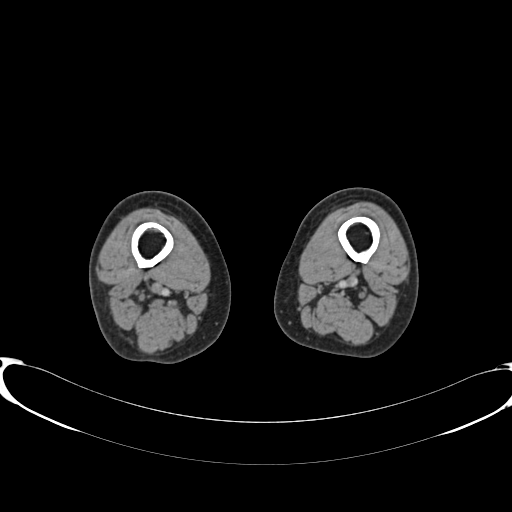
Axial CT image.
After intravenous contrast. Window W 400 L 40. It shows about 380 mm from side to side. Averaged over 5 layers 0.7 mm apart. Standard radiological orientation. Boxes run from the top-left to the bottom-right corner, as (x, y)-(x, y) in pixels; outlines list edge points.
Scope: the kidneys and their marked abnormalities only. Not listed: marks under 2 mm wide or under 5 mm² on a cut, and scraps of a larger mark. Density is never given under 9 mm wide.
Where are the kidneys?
The slice lies below the level of the kidneys, by roughly 45 cm; no kidney tissue is cut.
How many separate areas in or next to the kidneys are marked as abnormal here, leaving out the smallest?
None.